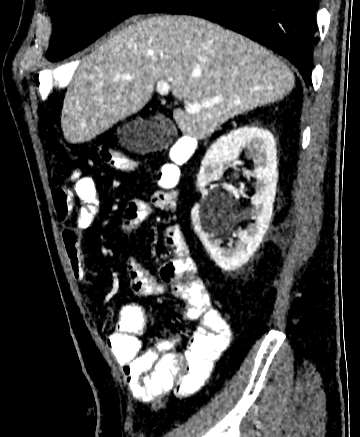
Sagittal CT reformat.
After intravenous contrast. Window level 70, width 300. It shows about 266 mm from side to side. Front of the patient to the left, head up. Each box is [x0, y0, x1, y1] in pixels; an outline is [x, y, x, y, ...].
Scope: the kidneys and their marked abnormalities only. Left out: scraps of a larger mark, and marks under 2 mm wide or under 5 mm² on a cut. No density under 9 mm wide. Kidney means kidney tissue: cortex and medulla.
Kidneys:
Right kidney tissue: [190, 124, 280, 274].
No focal abnormality is marked in the right kidney on this image.